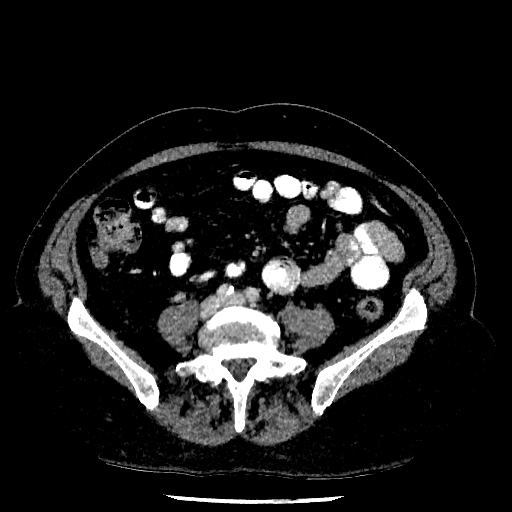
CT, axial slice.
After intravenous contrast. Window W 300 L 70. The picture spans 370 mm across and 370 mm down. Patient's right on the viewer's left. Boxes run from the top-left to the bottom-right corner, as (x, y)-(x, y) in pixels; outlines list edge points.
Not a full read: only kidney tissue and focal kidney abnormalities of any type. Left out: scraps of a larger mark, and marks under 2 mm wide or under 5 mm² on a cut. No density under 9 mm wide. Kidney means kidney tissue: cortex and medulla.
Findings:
This slice is less than 3 cm below the level of the kidneys and shows no kidney.